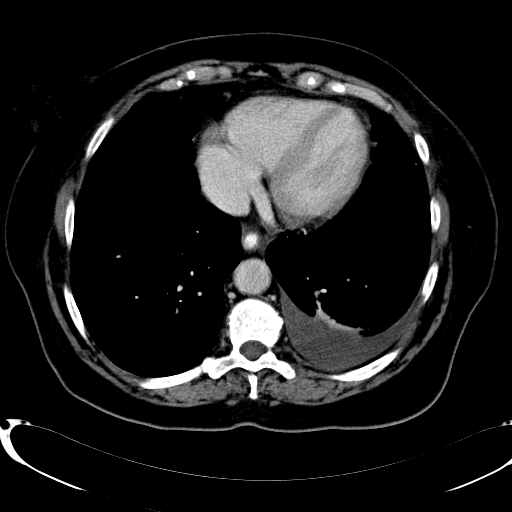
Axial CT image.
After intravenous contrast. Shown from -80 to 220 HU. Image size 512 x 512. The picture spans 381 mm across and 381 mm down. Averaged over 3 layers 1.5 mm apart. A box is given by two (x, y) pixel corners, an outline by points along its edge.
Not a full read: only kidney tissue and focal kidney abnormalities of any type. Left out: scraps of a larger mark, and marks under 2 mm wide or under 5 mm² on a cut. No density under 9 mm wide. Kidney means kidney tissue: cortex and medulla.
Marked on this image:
The slice lies above the level of the kidneys, by roughly 6 cm; no kidney tissue is cut.